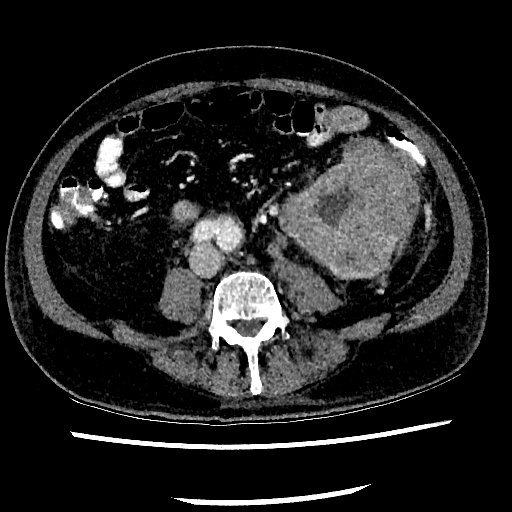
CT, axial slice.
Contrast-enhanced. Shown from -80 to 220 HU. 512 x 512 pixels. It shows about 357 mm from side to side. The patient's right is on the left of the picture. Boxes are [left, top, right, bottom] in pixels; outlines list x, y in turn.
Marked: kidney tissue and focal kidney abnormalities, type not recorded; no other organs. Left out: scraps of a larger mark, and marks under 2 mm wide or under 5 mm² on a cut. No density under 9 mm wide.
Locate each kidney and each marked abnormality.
This cut lies at the very end of the right kidney. On the left, this cut meets only the focal lesion; it joins the kidney tissue on other slices.
[{"finding": "focal lesion", "kidney": "left", "size": "104 mm", "density": "about 70 HU inside", "location": "outline [359, 138, 368, 138, 378, 141, 394, 152, 401, 154, 410, 162, 414, 169, 414, 179, 418, 194, 418, 209, 410, 235, 402, 245, 392, 252, 388, 259, 386, 267, 383, 271, 388, 277, 386, 285, 382, 285, 375, 280, 373, 276, 352, 279, 336, 273, 328, 265, 315, 257, 300, 245, 294, 237, 283, 227, 279, 218, 279, 208, 284, 201, 290, 198, 298, 197, 304, 193, 320, 175, 339, 163, 344, 157, 344, 151, 347, 145, 350, 142]"}]